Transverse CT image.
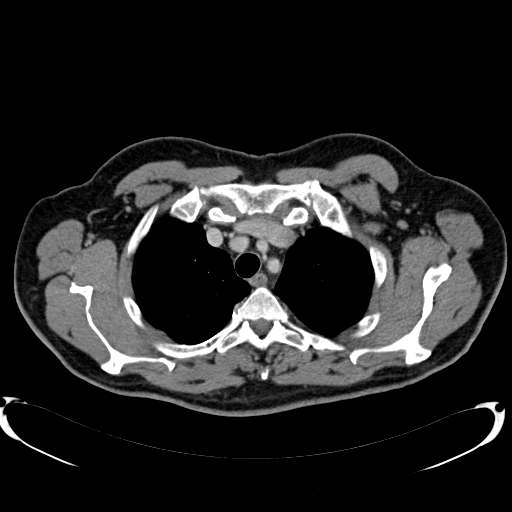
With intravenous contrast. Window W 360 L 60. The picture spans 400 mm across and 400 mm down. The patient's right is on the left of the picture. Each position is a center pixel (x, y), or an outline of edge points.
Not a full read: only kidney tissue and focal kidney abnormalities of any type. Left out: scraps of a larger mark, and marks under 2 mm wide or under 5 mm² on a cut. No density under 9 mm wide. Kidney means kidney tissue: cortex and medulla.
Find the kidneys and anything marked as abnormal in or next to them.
No kidney is on this slice, which lies roughly 20 cm above the level of the kidneys.